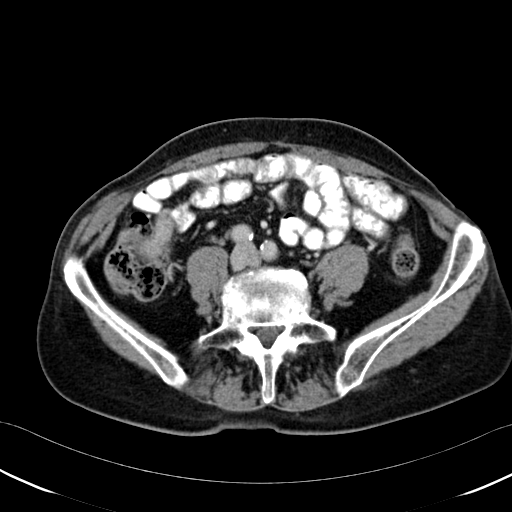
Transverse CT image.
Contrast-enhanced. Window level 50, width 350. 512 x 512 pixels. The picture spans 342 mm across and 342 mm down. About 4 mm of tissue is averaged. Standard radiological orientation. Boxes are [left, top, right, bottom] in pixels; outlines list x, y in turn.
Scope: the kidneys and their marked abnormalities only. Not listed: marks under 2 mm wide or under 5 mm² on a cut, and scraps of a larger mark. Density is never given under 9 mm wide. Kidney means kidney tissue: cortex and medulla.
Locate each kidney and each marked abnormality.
This slice is less than 3 cm below the level of the kidneys and shows no kidney.